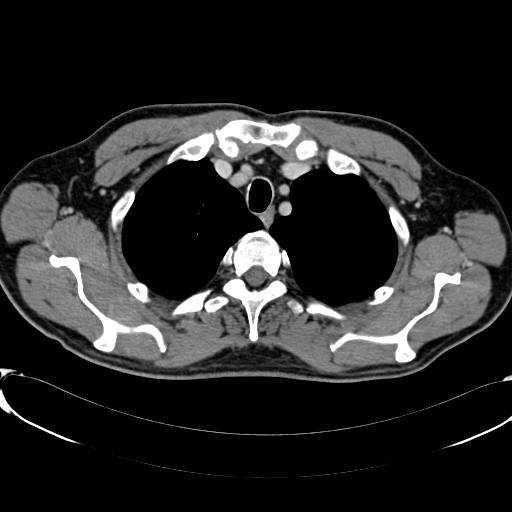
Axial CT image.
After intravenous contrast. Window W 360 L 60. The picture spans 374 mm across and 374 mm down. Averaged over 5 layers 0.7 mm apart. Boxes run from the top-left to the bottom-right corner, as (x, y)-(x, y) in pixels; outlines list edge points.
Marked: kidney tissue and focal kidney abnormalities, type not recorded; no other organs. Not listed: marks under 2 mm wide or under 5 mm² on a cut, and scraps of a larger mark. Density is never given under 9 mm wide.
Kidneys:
This slice is about 22 cm above the level of the kidneys and shows no kidney.